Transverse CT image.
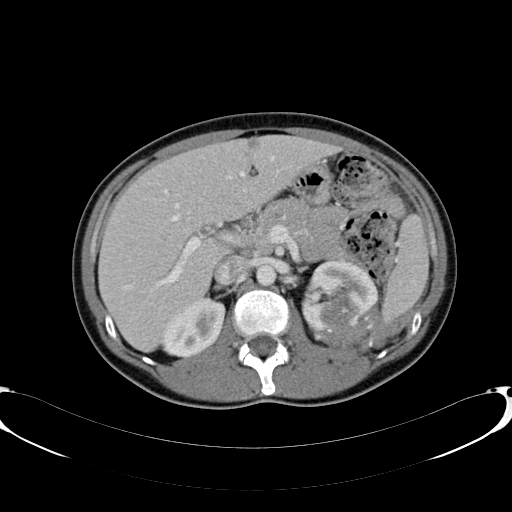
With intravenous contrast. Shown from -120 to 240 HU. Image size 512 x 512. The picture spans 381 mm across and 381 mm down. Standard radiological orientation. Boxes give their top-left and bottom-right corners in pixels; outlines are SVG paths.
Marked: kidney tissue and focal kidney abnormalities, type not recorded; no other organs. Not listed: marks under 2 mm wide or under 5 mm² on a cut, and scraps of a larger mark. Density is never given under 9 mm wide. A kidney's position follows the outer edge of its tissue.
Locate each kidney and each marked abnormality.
The right renal parenchyma is at x1=162 y1=297 x2=227 y2=359; the slice crosses its upper pole. Left kidney tissue: outline M325 261H340L358 267L372 281L377 292V301L371 311L352 324L350 321L358 313V308L353 304L347 295H341L338 298L333 299L322 311L321 316V321L329 328L313 333L309 329L308 322L304 314L303 299L309 292V283L313 273Z.
The left kidney has a focal abnormality of 73 x 45 mm, posterolateral part, outline M340 295H348L353 303L358 307V314L350 321L353 324L360 318H362L372 309L373 306L378 307V311L384 320L389 321L405 314H412V318L395 337H390L387 339H386L388 341H386L384 346L381 348L372 347L364 352H359L358 347L329 346L322 342L319 336L315 332L329 327L321 322L322 310L332 299L337 298Z; attenuation near 70 HU, lower than the kidney tissue beside it (about 135 HU).
The right kidney shows no marked focal abnormality here.